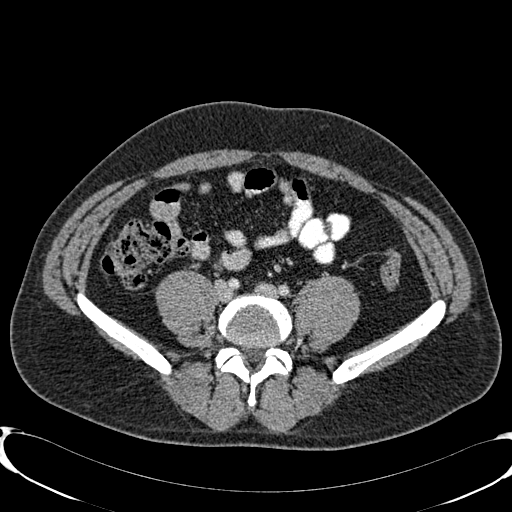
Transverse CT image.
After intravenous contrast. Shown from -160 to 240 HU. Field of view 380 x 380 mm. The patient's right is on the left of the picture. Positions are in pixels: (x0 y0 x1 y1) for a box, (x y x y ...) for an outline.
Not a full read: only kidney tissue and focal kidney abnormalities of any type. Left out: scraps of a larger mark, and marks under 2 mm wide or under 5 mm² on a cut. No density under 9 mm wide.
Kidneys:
No kidney is on this slice, which lies about 8 cm below the level of the kidneys.